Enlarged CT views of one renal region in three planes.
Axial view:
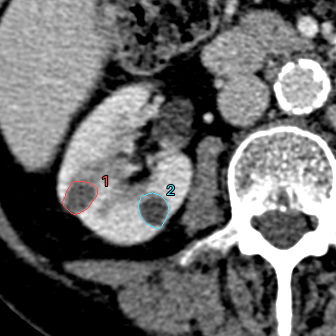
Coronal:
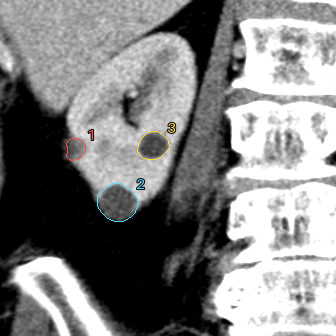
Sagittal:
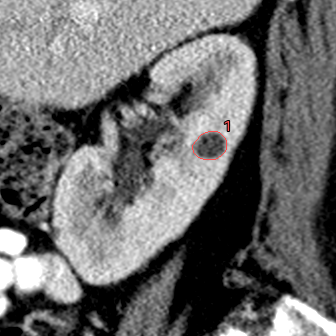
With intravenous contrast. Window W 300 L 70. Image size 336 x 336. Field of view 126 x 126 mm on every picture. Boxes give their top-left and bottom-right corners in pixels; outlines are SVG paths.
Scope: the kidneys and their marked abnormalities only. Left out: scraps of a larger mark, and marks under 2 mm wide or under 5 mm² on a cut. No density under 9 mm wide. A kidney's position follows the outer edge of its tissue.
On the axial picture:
Right kidney tissue: outline M133 84H153L154 94L159 96V105L157 107H146L144 109L142 125L130 131L128 135V142L123 144L118 151V156L121 159L128 160L133 166V170L126 180V182L131 188H136L147 181L150 178L154 165L157 163L160 153L166 152L181 153L185 158L190 160L191 180L187 196L184 198L179 209L169 219L165 218L168 211L167 206L160 197L152 194L143 197L140 204L142 216L148 223L158 227V232L149 241L122 243L110 241L104 237H101L91 229L84 226L76 213L86 208L94 198L96 194V189L94 187L84 183H75L70 188L66 199L63 200L59 199L57 194V180L68 146L77 128L82 124L84 119L87 118L89 114L95 110L97 106L107 97L111 96L113 92Z; the slice crosses its mid portion.
1. The right kidney has a focal lesion of 1.3 x 1.0 cm, posterolateral part, mean about 30 HU, darker than the nearby kidney tissue (about 120 HU).
2. Focal lesion of the right kidney, posteromedial part, 1.3 x 1.0 cm, average density 5 HU, near water density.
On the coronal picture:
Right kidney tissue: outline M156 32H177L187 42L195 60L196 89L189 111L187 124L176 147L172 164L166 178L159 189L139 208H136V200L133 195L128 190L118 185H115L107 189L100 197L96 196L95 187L76 163L82 154L84 148L80 142L69 136L68 110L72 105L76 92L91 75L119 53Z.
1. Focal lesion of the right kidney, lateral mid portion, 0.7 x 0.7 cm.
2. 1.4 x 1.3 cm focal lesion of the right kidney.
3. 1.1 x 0.9 cm focal lesion of the right kidney, medial part.
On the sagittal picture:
The right renal parenchyma is at x1=49 y1=30 x2=260 y2=289.
1. The right kidney has a focal lesion of 1.2 x 1.0 cm, posterior part.
Marked but not outlined on the picture:
Right renal focal lesion, at x1=49 y1=226 x2=62 y2=241; smaller than 5 mm in this plane.
The focal lesion at x1=138 y1=192 x2=170 y2=229 (axial), x1=137 y1=131 x2=170 y2=160 (coronal) and x1=192 y1=131 x2=227 y2=160 (sagittal) is one and the same: right kidney, posteromedial part, at the junction of the mid portion and upper pole, transverse 11 mm, AP 12 mm, craniocaudal 9 mm.